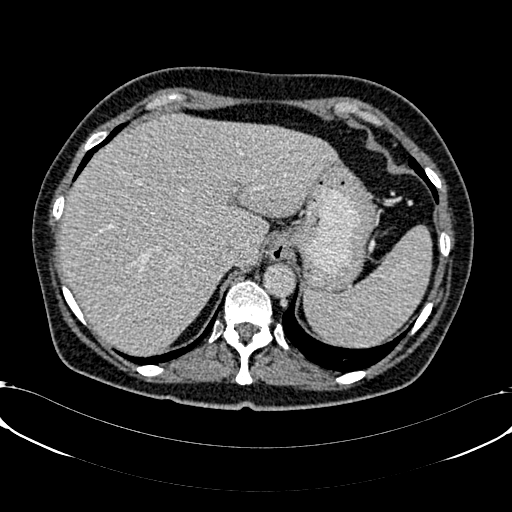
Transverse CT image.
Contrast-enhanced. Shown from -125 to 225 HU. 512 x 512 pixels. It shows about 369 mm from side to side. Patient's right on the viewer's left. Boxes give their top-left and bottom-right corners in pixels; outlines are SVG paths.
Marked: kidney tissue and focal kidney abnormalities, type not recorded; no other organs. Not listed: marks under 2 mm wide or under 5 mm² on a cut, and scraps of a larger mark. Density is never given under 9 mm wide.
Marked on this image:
This slice is about 3 cm above the level of the kidneys and shows no kidney.